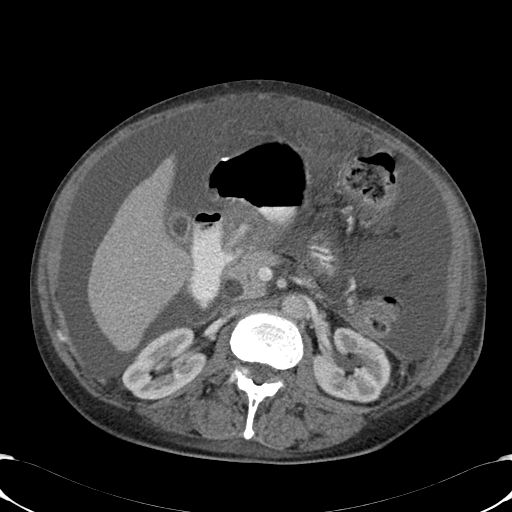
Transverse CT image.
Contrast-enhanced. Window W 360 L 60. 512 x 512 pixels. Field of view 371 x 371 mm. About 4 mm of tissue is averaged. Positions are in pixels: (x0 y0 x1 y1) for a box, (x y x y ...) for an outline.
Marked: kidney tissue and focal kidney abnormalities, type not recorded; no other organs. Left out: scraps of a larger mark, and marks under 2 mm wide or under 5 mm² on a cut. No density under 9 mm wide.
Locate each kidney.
Right kidney tissue: outline (177 328 189 328 190 330 192 330 193 344 190 346 190 350 203 353 206 356 206 364 204 365 203 370 200 372 200 374 197 376 195 380 191 382 189 385 186 385 181 391 175 393 174 395 162 397 161 399 139 399 133 393 128 391 124 386 123 375 127 368 135 361 139 353 146 345 149 344 153 339 158 338 160 335 169 333 170 331 176 330). Left kidney tissue: outline (336 328 350 330 369 339 382 351 384 357 386 357 387 361 389 362 389 379 387 383 386 382 384 384 378 396 372 399 374 401 356 402 343 400 325 392 318 385 315 379 314 360 315 357 320 354 319 353 327 353 334 358 339 363 341 370 346 374 354 375 358 370 359 365 356 360 351 356 340 354 336 349 334 344 334 332), at the level of its middle third.
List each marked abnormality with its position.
No focal lesion is recorded in either kidney on this cut.